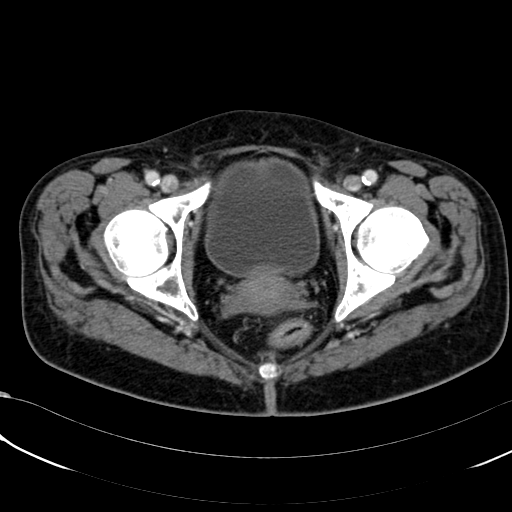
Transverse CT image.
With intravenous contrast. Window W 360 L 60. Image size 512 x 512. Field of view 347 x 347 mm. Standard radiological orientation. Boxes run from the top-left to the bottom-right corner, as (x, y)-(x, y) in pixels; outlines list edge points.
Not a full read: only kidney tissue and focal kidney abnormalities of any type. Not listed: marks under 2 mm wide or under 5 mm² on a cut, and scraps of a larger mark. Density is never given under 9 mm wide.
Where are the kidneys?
No kidney is on this slice, which lies roughly 14 cm below the level of the kidneys.
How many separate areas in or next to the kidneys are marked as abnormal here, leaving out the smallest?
None.